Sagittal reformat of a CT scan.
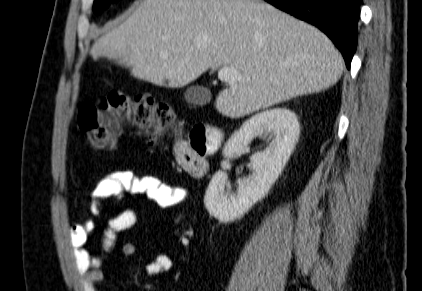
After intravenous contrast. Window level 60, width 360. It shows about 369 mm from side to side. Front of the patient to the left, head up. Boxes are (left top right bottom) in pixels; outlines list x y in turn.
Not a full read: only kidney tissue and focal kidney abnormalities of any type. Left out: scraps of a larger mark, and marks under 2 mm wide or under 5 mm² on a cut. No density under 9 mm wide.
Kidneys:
Right kidney tissue: (202 106 301 224).
No focal lesion is recorded in the right kidney on this cut.